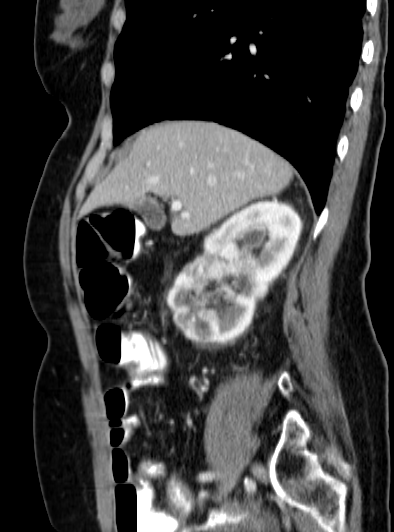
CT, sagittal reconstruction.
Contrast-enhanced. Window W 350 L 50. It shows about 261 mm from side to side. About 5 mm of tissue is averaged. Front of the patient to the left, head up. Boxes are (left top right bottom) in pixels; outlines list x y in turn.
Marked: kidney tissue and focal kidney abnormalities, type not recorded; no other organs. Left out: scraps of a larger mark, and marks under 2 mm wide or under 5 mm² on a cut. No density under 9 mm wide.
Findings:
Right kidney tissue: (165 199 304 349).
The right kidney shows no marked focal abnormality here.